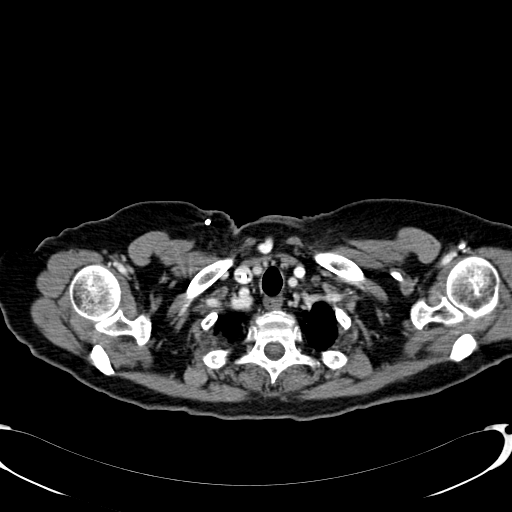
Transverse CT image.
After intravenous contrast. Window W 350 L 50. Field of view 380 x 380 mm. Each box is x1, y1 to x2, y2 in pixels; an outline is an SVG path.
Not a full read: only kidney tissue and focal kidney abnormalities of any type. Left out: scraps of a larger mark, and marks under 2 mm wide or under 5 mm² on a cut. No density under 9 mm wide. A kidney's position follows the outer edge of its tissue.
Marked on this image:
This slice is about 25 cm above the level of the kidneys and shows no kidney.